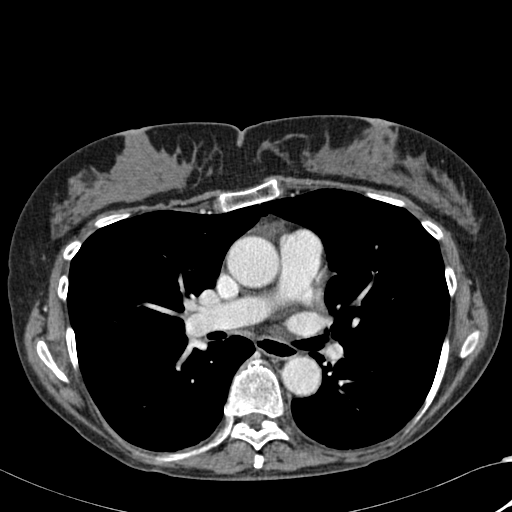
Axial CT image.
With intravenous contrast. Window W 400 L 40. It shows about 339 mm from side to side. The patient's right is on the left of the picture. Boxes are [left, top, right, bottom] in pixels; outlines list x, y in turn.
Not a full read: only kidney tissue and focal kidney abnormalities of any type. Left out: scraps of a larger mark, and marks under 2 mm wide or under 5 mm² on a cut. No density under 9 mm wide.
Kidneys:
No kidney is on this slice, which lies roughly 13 cm above the level of the kidney.